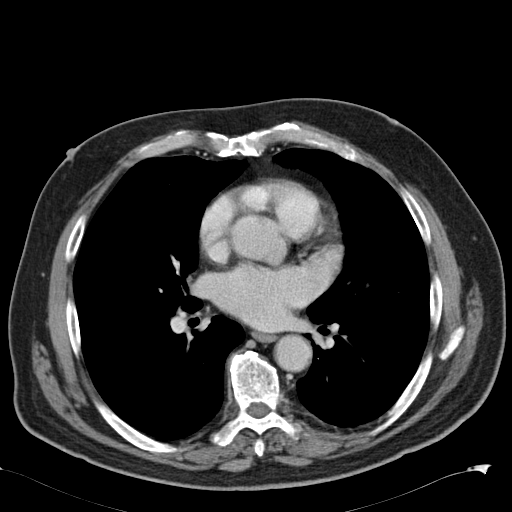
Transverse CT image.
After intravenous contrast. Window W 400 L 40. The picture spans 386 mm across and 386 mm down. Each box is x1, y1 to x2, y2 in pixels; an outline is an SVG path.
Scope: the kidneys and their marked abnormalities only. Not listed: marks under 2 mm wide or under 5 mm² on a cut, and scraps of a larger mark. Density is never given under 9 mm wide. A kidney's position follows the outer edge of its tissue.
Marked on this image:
This slice is roughly 15 cm above the level of the kidney and shows no kidney.